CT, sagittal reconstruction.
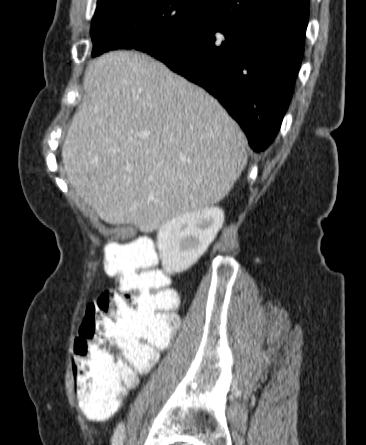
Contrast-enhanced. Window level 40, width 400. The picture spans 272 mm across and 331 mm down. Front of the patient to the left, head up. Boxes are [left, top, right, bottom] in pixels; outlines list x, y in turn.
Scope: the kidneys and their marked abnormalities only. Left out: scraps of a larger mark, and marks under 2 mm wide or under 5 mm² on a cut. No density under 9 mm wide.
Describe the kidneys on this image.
Right kidney tissue: outline [200, 208, 219, 208, 224, 211, 220, 228, 217, 234, 211, 241, 209, 247, 203, 253, 201, 258, 193, 266, 185, 270, 181, 270, 179, 272, 168, 272, 160, 257, 158, 248, 158, 234, 161, 232, 160, 231, 164, 228, 164, 226, 170, 222, 176, 220, 180, 216, 185, 216, 188, 212, 198, 210].
The right kidney shows no marked focal abnormality here.